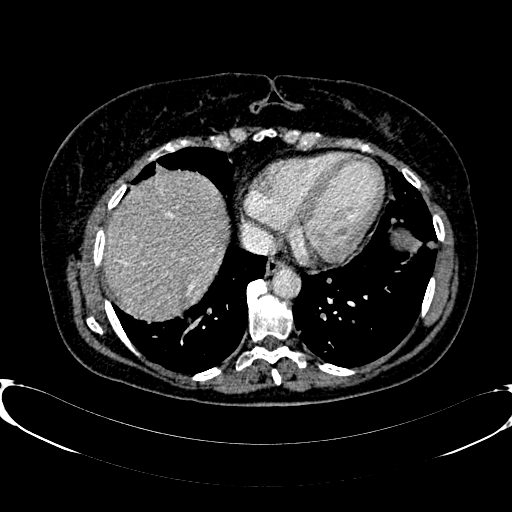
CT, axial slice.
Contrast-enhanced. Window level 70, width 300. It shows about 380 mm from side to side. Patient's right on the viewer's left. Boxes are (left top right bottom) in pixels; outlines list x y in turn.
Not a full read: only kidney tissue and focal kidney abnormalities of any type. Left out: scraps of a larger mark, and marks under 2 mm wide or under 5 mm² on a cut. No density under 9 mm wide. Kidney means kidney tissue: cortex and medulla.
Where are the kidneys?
The slice lies above the level of the kidneys, by about 5 cm; no kidney tissue is cut.
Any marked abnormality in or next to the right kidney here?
No.
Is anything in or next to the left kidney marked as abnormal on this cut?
No.